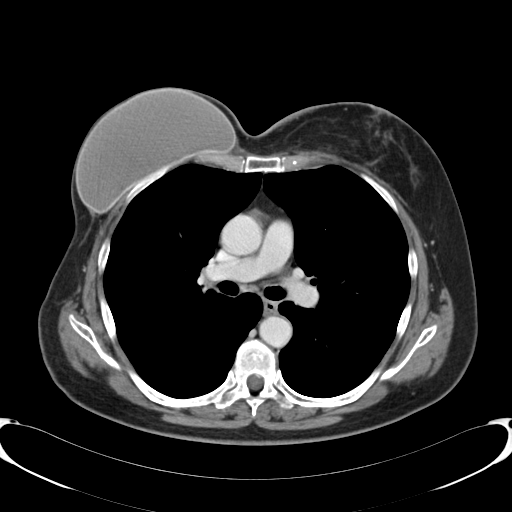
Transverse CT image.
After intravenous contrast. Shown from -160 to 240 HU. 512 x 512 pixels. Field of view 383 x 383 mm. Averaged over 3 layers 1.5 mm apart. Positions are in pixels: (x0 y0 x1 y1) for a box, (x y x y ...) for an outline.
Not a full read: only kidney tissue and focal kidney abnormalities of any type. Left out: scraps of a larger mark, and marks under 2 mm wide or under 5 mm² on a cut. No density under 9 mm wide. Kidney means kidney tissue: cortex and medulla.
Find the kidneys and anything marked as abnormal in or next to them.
No kidney is on this slice, which lies about 15 cm above the level of the kidneys.